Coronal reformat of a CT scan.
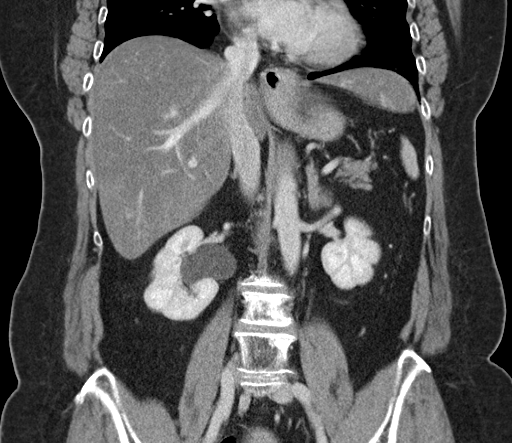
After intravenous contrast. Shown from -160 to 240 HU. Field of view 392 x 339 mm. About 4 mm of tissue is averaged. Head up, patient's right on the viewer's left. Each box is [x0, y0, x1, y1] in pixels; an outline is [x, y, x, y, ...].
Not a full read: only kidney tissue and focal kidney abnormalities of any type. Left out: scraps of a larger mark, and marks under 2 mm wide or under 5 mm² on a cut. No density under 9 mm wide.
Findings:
Right kidney [143, 224, 220, 323]. Left kidney [319, 216, 382, 291].
No focal abnormality is recorded in either kidney on this cut.